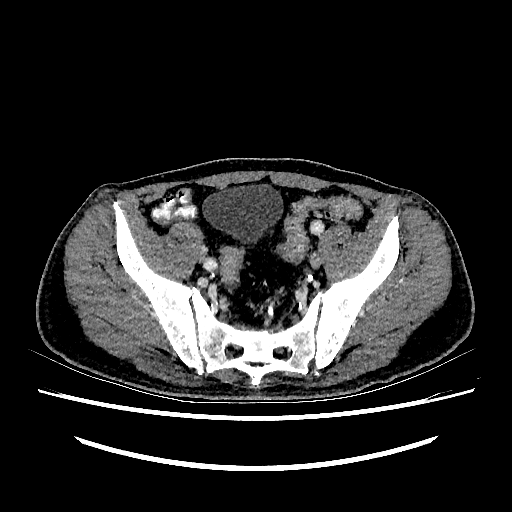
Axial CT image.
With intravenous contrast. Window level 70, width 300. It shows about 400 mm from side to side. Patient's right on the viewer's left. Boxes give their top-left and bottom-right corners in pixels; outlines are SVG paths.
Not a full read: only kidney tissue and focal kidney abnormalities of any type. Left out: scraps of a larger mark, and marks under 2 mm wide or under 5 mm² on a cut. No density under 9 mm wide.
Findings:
No kidney is on this slice, which lies about 10 cm below the level of the kidneys.